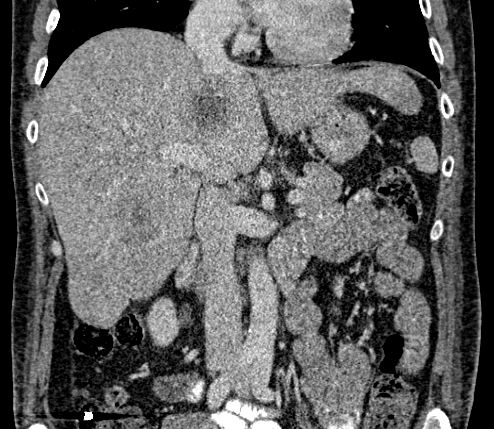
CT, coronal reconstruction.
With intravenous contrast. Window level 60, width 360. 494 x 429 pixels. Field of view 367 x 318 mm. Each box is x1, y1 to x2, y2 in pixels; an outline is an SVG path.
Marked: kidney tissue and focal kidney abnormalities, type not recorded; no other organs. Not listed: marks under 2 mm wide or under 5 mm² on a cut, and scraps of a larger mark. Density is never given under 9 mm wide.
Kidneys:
The right renal parenchyma is at x1=147 y1=298 x2=178 y2=346. No left kidney on this image.
No abnormality is recorded in the right kidney on this cut.